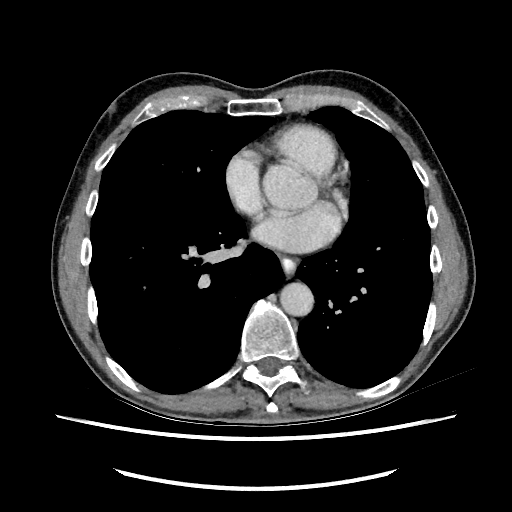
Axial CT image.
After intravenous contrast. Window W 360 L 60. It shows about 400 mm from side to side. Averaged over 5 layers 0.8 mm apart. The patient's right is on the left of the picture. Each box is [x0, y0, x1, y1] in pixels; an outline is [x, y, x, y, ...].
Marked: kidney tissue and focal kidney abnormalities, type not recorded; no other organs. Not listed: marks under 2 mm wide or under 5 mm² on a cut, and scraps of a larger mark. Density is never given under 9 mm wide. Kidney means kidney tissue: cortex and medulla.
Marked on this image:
The slice lies above the level of the kidneys, by about 9 cm; no kidney tissue is cut.